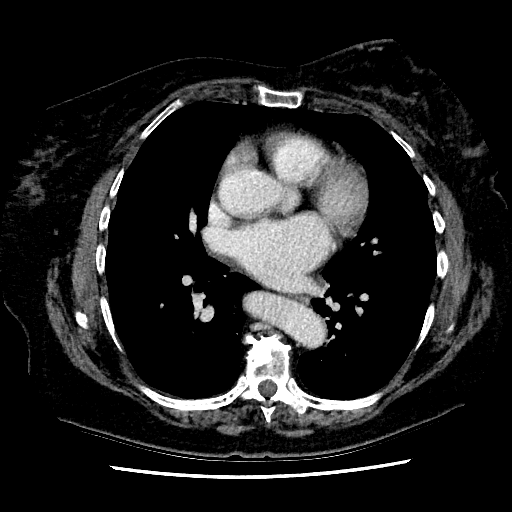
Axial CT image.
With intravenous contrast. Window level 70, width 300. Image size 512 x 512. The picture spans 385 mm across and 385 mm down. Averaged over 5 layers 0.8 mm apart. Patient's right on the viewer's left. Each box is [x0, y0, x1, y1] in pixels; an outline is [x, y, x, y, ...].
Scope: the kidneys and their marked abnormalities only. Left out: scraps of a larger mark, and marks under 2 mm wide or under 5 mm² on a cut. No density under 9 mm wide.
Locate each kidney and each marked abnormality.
No kidney is on this slice, which lies roughly 6 cm above the level of the kidneys.